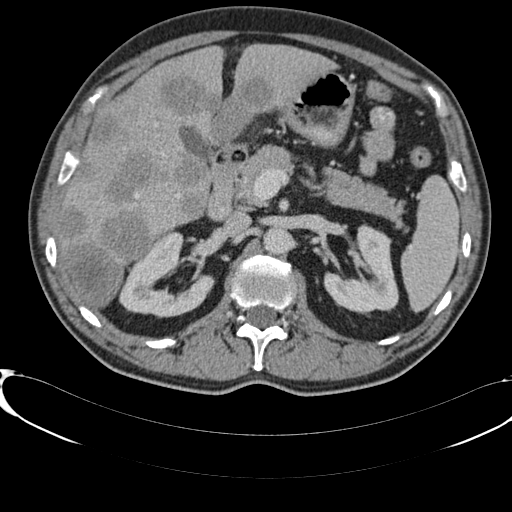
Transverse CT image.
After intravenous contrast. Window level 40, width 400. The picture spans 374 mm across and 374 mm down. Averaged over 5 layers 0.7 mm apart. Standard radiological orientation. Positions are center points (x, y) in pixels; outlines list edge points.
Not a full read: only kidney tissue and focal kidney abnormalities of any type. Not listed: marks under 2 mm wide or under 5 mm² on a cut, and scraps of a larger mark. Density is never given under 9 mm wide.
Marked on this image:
Right kidney tissue: outline (174, 233) (181, 234) (182, 237) (182, 246) (181, 251) (179, 252) (177, 263) (171, 269) (166, 277) (157, 280) (155, 285) (153, 286) (153, 289) (156, 292) (160, 291) (177, 296) (179, 293) (188, 290) (194, 283) (198, 282) (201, 277) (208, 275) (209, 277) (214, 279) (214, 283) (209, 288) (207, 294) (205, 295) (203, 303) (198, 305) (196, 308) (191, 309) (190, 311) (169, 317) (162, 317) (152, 313) (130, 311) (129, 309) (125, 308) (125, 306) (120, 303) (120, 294) (122, 293) (123, 287) (126, 284) (127, 278) (129, 277) (131, 270) (138, 261) (144, 258) (146, 253) (150, 251) (157, 242) (162, 240) (167, 235), at the level of its interpolar region. Left kidney tissue: outline (361, 226) (370, 227) (371, 229) (374, 229) (376, 231) (379, 231) (380, 233) (385, 234) (389, 238) (390, 259) (392, 260) (394, 278) (396, 279) (398, 301) (396, 307) (388, 309) (387, 311) (382, 311) (381, 309) (375, 309) (371, 312) (356, 312) (352, 311) (351, 309) (342, 307) (341, 305) (335, 303) (334, 299) (330, 296) (330, 294) (327, 292) (326, 287) (324, 286) (324, 277) (326, 276) (327, 272) (330, 272) (331, 274) (338, 275) (345, 281) (352, 281) (355, 279) (356, 281) (371, 282) (374, 280) (374, 276) (371, 274) (370, 268) (368, 267) (368, 264) (360, 251) (359, 242) (357, 241) (357, 234); the slice crosses its interpolar region.
No focal abnormality is marked in the left kidney on this image.